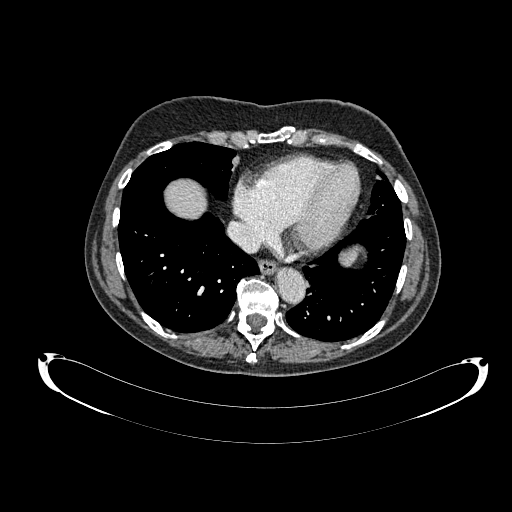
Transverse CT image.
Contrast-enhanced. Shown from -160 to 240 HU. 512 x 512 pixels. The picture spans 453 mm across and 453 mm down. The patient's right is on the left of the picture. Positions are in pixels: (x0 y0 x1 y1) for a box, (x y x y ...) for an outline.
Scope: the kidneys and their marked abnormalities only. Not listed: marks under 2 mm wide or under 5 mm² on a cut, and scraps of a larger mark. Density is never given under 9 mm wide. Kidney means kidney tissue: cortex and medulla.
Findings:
This slice is about 7 cm above the level of the kidneys and shows no kidney.